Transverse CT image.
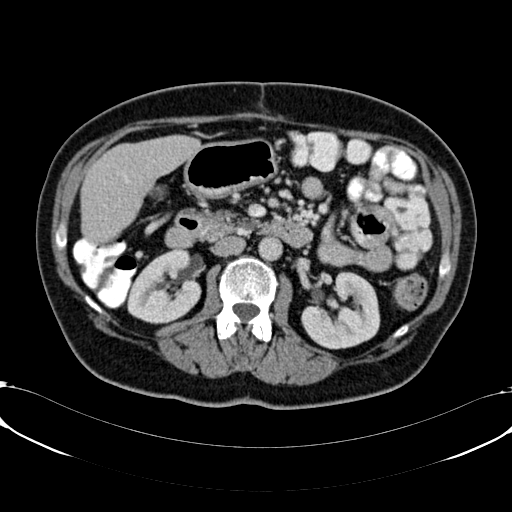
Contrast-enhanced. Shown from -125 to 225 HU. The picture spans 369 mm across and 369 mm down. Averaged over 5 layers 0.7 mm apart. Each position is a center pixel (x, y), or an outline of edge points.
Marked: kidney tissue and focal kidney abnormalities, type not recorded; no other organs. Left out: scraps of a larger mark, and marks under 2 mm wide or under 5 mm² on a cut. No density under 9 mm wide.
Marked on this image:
Right kidney tissue: outline (175, 250) (186, 251) (189, 254) (188, 263) (182, 268) (181, 266) (177, 272) (173, 274) (163, 275) (158, 285) (160, 288) (166, 288) (165, 290) (169, 294) (169, 297) (171, 299) (181, 291) (184, 281) (195, 281) (199, 284) (202, 289) (202, 294) (199, 301) (188, 313) (173, 322) (150, 323) (137, 317) (134, 317) (128, 310) (128, 298) (135, 281) (142, 271) (156, 258) (164, 253); the slice crosses its mid portion. Left kidney tissue: outline (340, 273) (357, 274) (366, 280) (373, 287) (377, 296) (381, 323) (379, 330) (371, 339) (351, 348) (330, 350) (314, 342) (309, 337) (303, 326) (302, 314) (306, 307) (314, 306) (324, 309) (334, 321) (338, 317) (338, 312) (342, 308) (350, 309) (353, 312) (357, 311) (358, 305) (351, 297) (348, 297) (345, 301) (341, 301) (339, 298) (338, 289) (335, 285) (335, 279) (336, 276), cut through its mid portion.
No focal lesion is recorded in the right kidney on this cut.